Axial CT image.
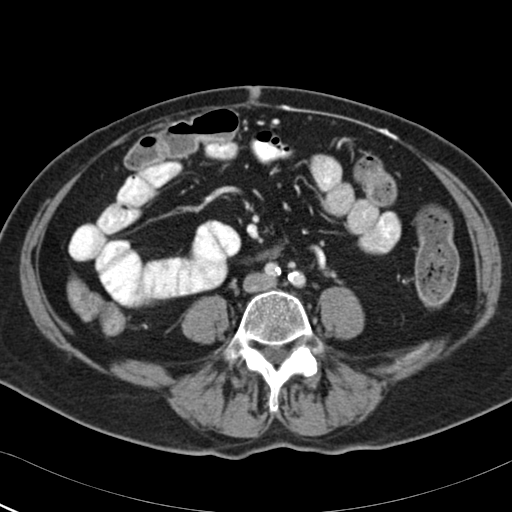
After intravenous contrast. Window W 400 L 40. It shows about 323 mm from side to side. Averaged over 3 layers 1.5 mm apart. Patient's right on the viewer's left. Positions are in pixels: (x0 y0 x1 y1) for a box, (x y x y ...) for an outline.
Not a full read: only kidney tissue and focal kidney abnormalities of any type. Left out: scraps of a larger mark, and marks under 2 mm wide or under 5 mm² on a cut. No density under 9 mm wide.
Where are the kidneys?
This slice is less than 3 cm below the level of the kidneys and shows no kidney.
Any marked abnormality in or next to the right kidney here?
No.
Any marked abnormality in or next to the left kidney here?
No.